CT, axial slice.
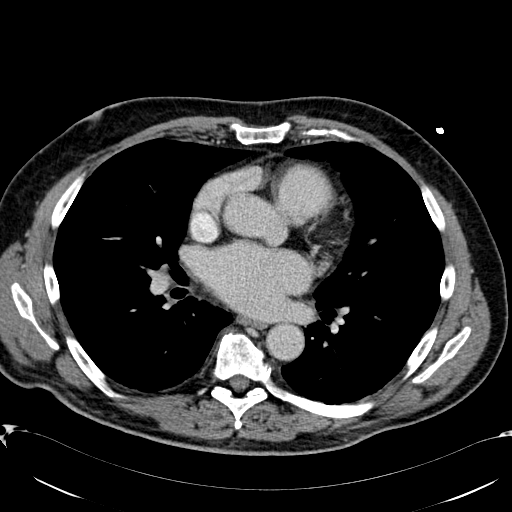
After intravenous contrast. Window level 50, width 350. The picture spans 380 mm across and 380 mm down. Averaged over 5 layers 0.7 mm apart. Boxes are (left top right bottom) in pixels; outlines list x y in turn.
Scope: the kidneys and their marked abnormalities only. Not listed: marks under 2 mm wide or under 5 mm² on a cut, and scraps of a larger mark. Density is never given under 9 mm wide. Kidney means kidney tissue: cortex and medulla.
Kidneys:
This slice is roughly 14 cm above the level of the kidney and shows no kidney.